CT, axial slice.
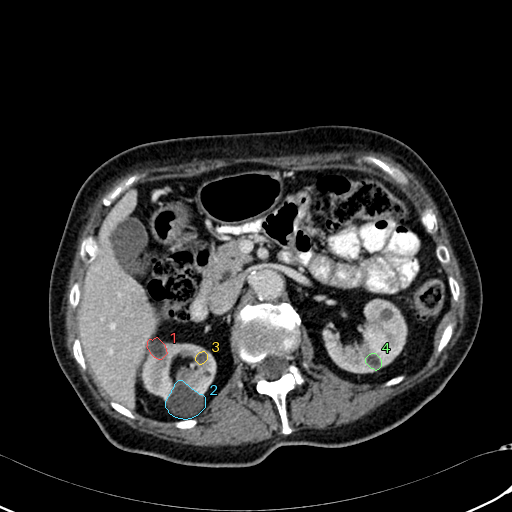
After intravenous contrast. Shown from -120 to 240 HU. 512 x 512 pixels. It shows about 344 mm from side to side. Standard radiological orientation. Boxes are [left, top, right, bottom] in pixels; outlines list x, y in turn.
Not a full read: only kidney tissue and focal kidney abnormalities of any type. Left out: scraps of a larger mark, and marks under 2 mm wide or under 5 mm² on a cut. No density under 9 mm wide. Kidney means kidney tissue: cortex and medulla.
Right kidney tissue: outline [164, 343, 173, 343, 177, 345, 193, 345, 206, 350, 212, 356, 216, 362, 216, 374, 214, 380, 204, 393, 204, 396, 199, 396, 182, 382, 179, 382, 176, 385, 173, 393, 166, 404, 159, 396, 155, 395, 147, 389, 143, 378, 144, 365, 150, 352, 159, 358, 161, 358, 166, 353, 163, 344], at the level of its upper pole. Left kidney tissue: outline [376, 299, 386, 300, 389, 302, 403, 317, 407, 326, 407, 339, 405, 347, 399, 356, 383, 369, 379, 368, 379, 359, 375, 355, 370, 356, 367, 359, 367, 362, 372, 367, 377, 369, 377, 372, 355, 373, 353, 371, 346, 370, 337, 365, 328, 354, 323, 339, 324, 332, 327, 330, 334, 338, 340, 340, 344, 344, 349, 344, 354, 341, 363, 341, 365, 335, 371, 331, 371, 321, 365, 307, 368, 302]; the slice crosses its interpolar region.
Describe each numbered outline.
1. The right kidney has an abnormality of 1.4 x 1.0 cm, anterolateral part, attenuation near 0 HU, close to water in density, lower than the kidney tissue beside it (about 105 HU).
2. The right kidney has an abnormality of 2.5 x 2.5 cm, posterior part, mean about 10 HU, close to water in density, darker than the nearby kidney tissue (about 105 HU).
3. 0.7 x 0.6 cm abnormality of the right kidney, anteromedial part.
4. 1.0 x 0.8 cm abnormality of the left kidney, posterior part.
Marked but not outlined on the picture:
Right renal abnormality, at [203, 370, 212, 377]; under 5 mm on this cut.
Left renal abnormality, at [380, 308, 394, 321]; seen only at its margin on this cut.